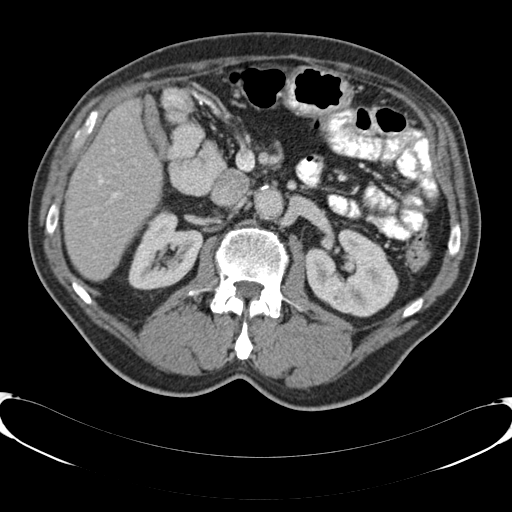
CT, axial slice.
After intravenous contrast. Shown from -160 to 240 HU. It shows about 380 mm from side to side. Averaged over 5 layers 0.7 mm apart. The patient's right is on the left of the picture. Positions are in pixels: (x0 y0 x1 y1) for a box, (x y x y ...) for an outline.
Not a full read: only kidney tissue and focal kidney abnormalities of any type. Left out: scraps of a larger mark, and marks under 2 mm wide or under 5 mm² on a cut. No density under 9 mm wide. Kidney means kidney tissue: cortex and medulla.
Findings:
The right renal parenchyma is at (128 211 205 291). The left renal parenchyma is at (304 229 400 319), at the level of its interpolar region.
No focal lesion is recorded in either kidney on this cut.